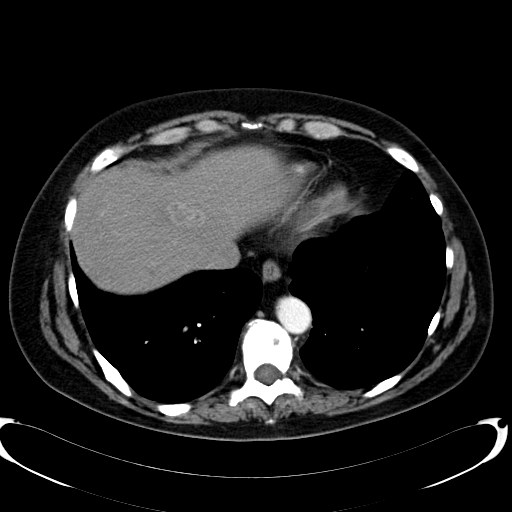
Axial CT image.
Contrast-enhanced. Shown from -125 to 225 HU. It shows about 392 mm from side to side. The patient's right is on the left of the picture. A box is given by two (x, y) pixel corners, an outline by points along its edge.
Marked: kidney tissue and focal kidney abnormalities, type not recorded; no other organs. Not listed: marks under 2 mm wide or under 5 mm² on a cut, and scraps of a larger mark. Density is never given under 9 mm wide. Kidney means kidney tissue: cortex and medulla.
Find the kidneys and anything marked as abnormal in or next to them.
This slice is roughly 7 cm above the level of the kidneys and shows no kidney.